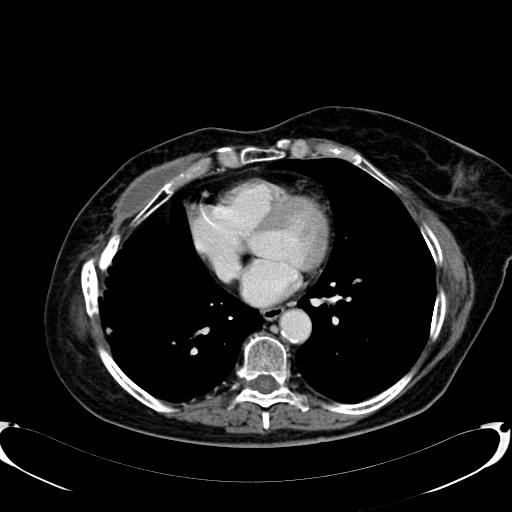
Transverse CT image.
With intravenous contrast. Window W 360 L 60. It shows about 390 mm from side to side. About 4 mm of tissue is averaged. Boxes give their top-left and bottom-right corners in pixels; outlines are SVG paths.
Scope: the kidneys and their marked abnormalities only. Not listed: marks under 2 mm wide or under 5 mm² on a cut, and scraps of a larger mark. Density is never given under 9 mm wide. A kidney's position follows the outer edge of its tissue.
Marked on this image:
No kidney is on this slice, which lies roughly 11 cm above the level of the kidney.